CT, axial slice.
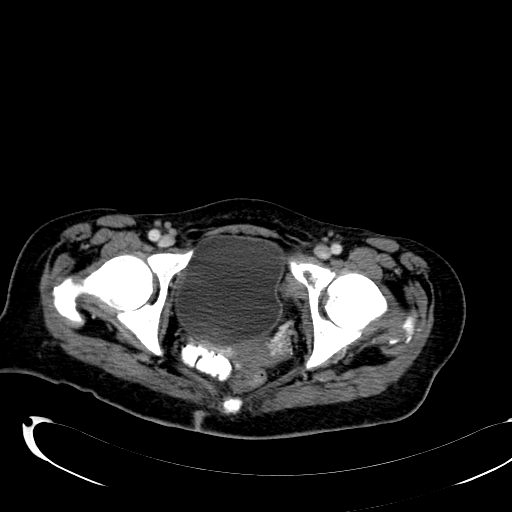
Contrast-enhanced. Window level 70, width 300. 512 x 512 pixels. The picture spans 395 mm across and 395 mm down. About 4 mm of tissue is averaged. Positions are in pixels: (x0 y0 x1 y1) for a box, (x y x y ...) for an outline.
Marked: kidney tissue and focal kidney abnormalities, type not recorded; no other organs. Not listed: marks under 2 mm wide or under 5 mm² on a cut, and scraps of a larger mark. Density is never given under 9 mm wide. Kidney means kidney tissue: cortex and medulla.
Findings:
No kidney is on this slice, which lies roughly 14 cm below the level of the kidneys.